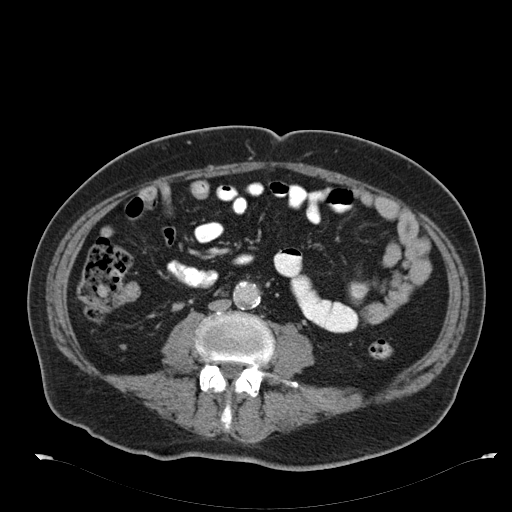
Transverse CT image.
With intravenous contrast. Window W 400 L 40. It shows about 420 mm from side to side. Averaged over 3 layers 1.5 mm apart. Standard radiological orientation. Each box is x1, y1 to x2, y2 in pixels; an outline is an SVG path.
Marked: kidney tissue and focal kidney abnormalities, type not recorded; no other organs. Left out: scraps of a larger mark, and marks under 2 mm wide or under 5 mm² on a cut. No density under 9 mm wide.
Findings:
No kidney is on this slice, which lies about 3 cm below the level of the kidneys.